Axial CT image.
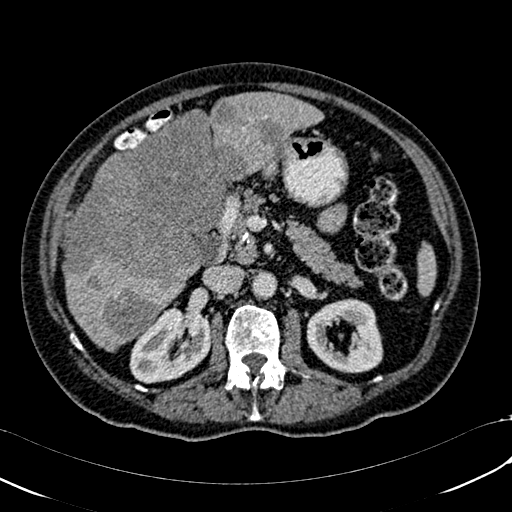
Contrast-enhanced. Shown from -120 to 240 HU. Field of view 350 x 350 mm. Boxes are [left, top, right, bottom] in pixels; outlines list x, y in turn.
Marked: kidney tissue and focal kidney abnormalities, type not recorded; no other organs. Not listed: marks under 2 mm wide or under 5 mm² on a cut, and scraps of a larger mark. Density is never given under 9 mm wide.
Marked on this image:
The right renal parenchyma is at [128, 307, 213, 385]. Left kidney tissue: [306, 297, 386, 374].
No focal abnormality is marked in either kidney on this image.